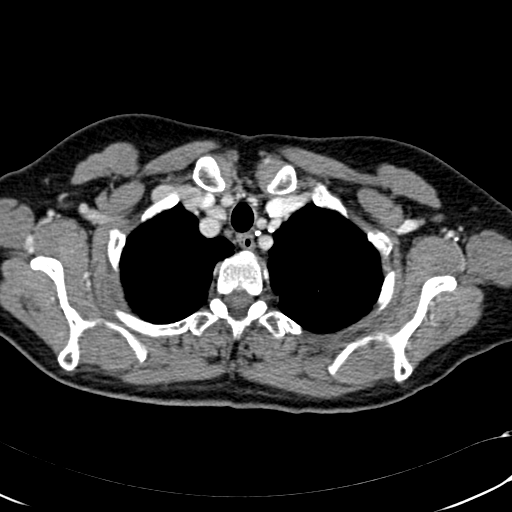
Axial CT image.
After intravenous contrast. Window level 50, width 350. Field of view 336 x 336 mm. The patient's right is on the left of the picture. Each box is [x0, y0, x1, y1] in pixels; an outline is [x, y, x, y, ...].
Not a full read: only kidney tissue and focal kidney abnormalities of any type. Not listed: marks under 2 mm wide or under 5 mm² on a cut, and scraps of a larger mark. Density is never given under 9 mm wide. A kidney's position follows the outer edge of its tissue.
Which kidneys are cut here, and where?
The slice lies above the level of the kidneys, by about 24 cm; no kidney tissue is cut.
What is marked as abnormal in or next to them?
None.